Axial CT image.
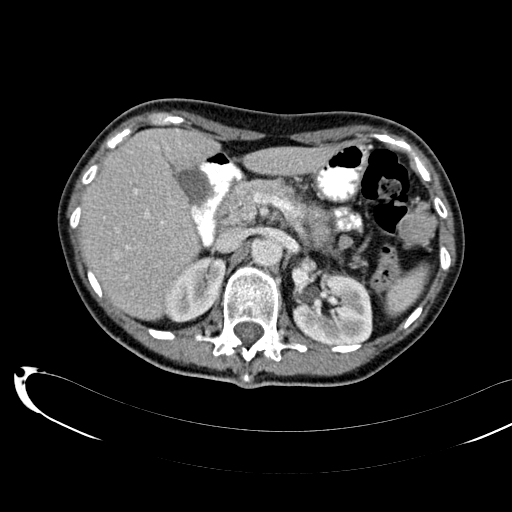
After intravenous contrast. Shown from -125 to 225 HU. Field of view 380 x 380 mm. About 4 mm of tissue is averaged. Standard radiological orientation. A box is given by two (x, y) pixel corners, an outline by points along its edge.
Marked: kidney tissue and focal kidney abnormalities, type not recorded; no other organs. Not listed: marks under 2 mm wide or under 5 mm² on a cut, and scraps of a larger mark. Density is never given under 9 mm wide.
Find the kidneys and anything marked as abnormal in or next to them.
Right kidney tissue: (164, 257)-(227, 324), at the level of its upper third. Left kidney tissue: (292, 273)-(374, 347), cut through its middle third.
No focal abnormality is marked in either kidney on this image.